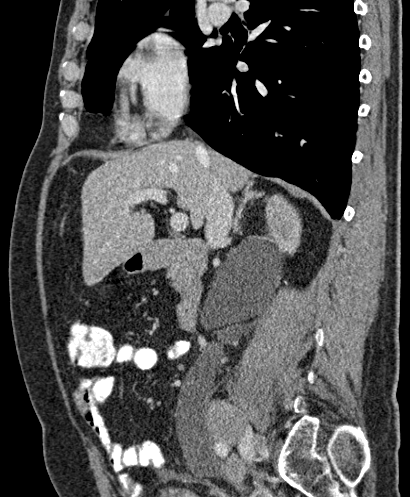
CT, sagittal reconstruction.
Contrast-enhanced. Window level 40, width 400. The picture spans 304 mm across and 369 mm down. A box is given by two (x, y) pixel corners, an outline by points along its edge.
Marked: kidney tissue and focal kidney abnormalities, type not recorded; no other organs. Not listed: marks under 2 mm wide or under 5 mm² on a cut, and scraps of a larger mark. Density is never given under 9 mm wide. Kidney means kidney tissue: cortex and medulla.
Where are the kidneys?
Right kidney tissue: (265, 195)-(305, 255).
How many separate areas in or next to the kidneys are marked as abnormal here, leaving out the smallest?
None.
No lesion is recorded in the right kidney on this cut.